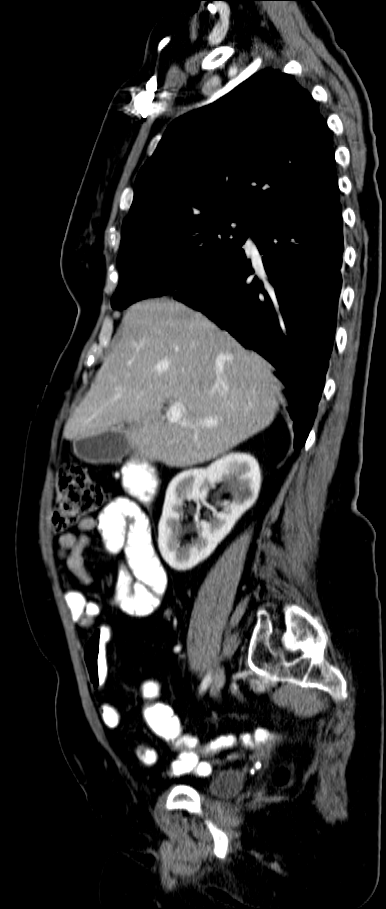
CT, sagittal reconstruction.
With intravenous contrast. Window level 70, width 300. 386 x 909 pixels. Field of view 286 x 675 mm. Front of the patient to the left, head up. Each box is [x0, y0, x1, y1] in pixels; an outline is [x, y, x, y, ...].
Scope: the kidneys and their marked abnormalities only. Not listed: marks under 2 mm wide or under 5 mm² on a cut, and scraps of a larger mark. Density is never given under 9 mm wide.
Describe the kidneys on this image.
Right kidney tissue: outline [231, 451, 244, 451, 251, 455, 259, 463, 261, 471, 261, 486, 259, 495, 255, 502, 240, 517, 213, 552, 187, 572, 178, 572, 161, 555, 158, 546, 158, 526, 165, 504, 166, 493, 170, 486, 170, 483, 174, 477, 183, 471, 209, 465, 221, 455].
The right kidney has a focal abnormality of 13 x 10 mm, posterior part, at [235, 486, 253, 502].